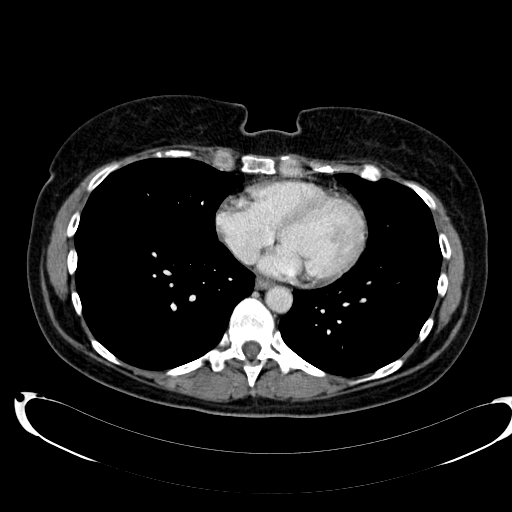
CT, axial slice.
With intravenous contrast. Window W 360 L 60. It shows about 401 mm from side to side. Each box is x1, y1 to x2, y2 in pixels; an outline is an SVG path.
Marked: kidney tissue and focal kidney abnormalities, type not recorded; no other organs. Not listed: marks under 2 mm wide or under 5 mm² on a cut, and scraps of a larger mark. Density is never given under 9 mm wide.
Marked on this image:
This slice is roughly 9 cm above the level of the kidneys and shows no kidney.